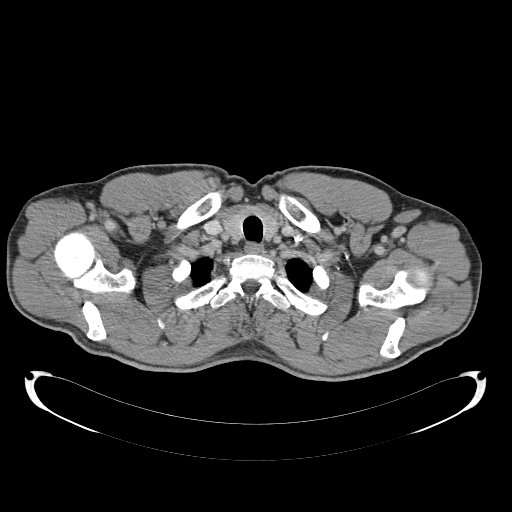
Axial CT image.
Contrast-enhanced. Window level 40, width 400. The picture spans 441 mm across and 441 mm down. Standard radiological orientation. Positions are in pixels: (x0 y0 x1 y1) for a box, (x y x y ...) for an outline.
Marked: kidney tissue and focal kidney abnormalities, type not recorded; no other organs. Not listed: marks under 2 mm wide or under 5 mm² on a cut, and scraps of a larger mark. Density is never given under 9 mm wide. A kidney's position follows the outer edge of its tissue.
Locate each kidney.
The slice lies above the level of the kidneys, by roughly 28 cm; no kidney tissue is cut.
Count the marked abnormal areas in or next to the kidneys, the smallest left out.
None.